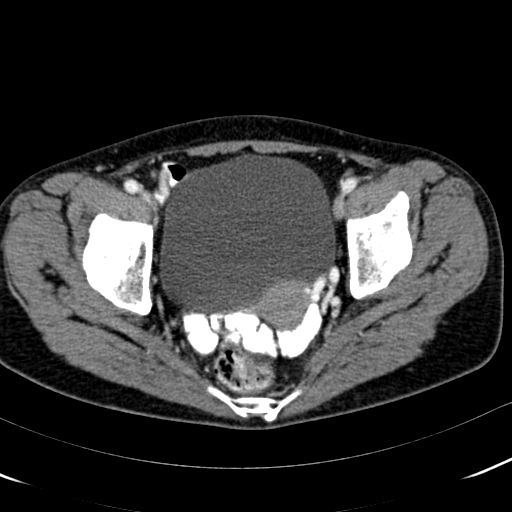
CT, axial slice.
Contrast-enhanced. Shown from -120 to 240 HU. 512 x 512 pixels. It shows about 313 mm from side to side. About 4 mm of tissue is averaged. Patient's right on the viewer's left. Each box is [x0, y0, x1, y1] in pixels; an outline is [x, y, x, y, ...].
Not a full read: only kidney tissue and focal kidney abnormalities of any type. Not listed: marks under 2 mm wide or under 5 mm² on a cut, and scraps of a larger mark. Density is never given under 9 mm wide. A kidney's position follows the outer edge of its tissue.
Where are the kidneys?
No kidney is on this slice, which lies roughly 15 cm below the level of the kidneys.
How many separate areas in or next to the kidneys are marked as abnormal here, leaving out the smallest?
None.